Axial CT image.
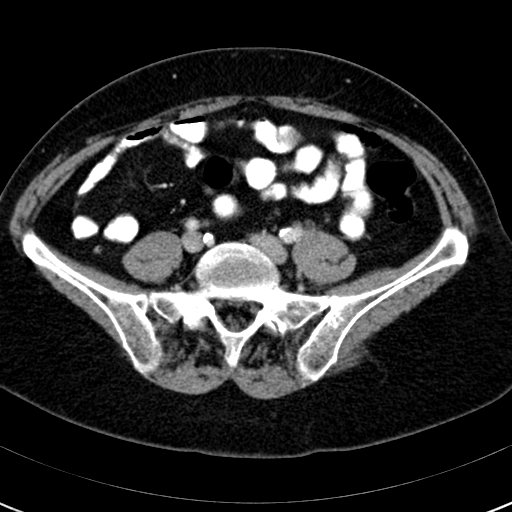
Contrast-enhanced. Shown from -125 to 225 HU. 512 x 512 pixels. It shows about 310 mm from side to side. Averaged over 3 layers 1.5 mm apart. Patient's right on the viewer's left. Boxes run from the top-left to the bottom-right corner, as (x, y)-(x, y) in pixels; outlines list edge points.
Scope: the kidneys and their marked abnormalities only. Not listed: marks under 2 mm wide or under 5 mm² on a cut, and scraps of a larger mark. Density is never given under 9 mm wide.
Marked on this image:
This slice is roughly 9 cm below the level of the kidneys and shows no kidney.